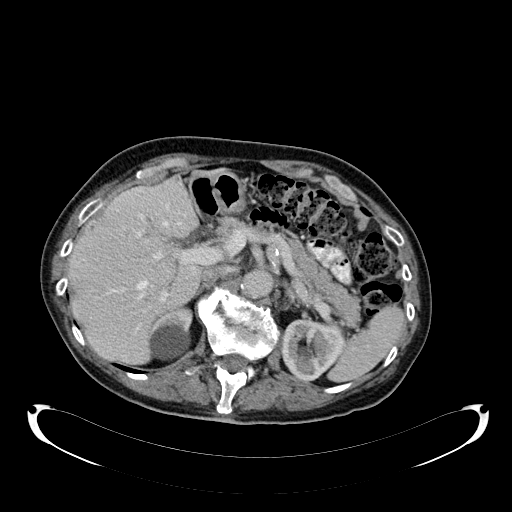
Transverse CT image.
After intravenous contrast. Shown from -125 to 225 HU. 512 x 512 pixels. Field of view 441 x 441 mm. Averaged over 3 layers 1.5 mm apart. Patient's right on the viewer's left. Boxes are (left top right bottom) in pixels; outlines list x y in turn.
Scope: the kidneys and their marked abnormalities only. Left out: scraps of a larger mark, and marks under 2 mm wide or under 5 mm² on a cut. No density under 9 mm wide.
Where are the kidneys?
Right kidney tissue: outline (178 309 189 309 192 313 191 326 188 329 187 332 184 331 183 328 180 325 176 325 173 323 170 325 166 324 160 327 156 331 153 331 154 324 158 321 158 319 161 316 163 316 165 313 169 312 171 310 177 310), at the level of its upper pole. Left kidney tissue: outline (295 320 311 320 314 323 314 322 332 326 335 329 339 330 345 338 342 343 342 349 337 360 334 361 332 365 322 375 313 381 302 381 299 378 295 377 289 372 286 364 282 359 284 331 286 330 287 326 290 323 294 322); the slice crosses its upper pole.
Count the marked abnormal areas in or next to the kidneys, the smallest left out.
One.
- The right kidney has a lesion of 3.7 x 3.0 cm, posterior part, at (148 322 192 361); mean about 5 HU, near water density.
No focal abnormality is marked in the left kidney on this image.